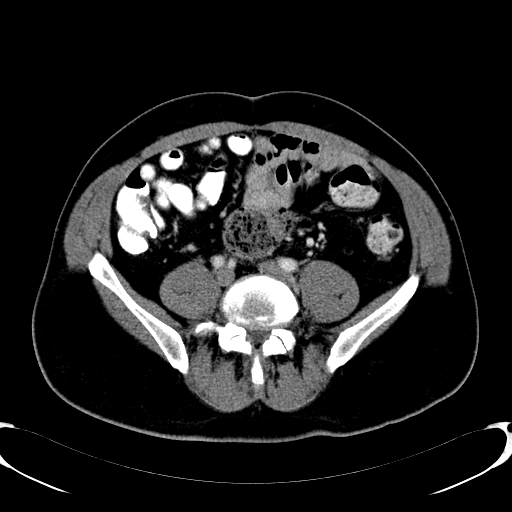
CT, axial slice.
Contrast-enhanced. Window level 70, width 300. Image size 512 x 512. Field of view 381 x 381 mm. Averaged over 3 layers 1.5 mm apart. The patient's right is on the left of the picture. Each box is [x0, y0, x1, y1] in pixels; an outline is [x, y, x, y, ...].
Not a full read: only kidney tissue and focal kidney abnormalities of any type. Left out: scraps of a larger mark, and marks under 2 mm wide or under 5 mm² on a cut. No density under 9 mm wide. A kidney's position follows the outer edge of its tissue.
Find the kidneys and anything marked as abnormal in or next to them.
The slice lies below the level of the kidneys, by roughly 6 cm; no kidney tissue is cut.